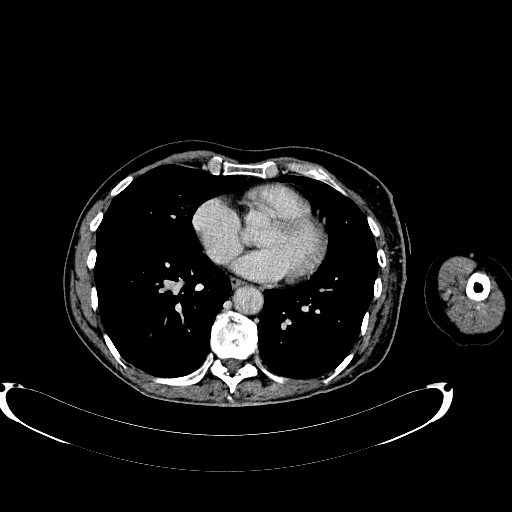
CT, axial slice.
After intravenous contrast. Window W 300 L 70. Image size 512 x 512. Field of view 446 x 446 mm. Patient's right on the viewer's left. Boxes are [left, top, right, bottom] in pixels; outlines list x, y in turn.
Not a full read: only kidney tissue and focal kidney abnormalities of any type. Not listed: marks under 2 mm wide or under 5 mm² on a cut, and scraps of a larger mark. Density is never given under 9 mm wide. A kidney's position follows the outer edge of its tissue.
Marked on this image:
The slice lies above the level of the kidneys, by roughly 10 cm; no kidney tissue is cut.